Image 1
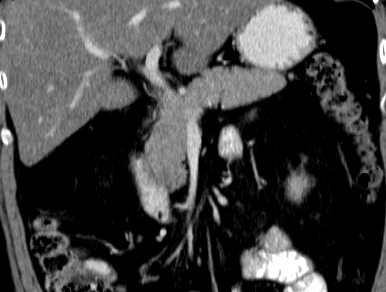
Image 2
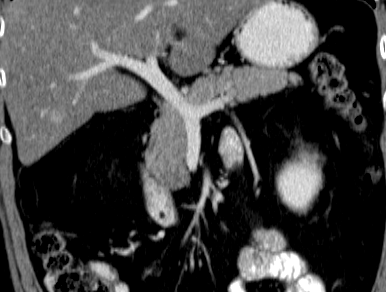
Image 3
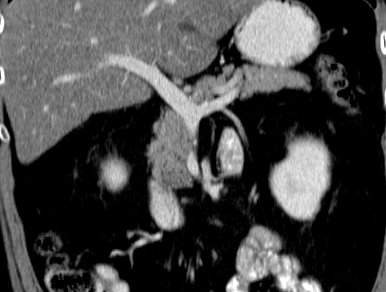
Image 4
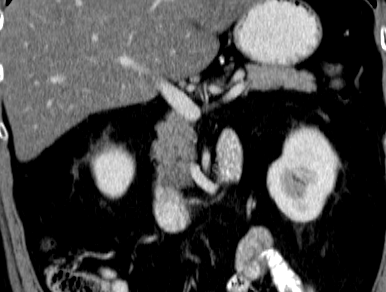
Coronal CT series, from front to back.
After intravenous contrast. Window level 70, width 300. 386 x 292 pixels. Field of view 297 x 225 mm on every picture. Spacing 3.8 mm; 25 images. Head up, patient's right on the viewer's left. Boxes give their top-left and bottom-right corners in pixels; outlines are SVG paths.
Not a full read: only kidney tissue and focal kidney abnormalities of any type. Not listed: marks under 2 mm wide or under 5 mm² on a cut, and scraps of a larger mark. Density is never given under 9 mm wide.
The left kidney comes into view on image 1. The right kidney comes into view on image 3. On image 3, right kidney x1=102 y1=160 x2=129 y2=191 and left kidney x1=269 y1=140 x2=330 y2=221. Images 1 to 4: no focal lesion recorded.
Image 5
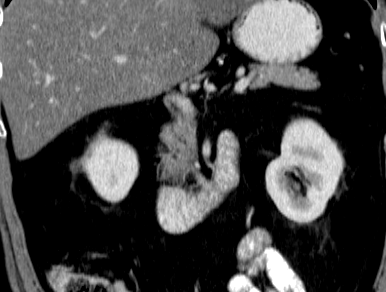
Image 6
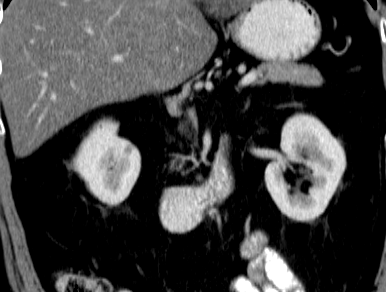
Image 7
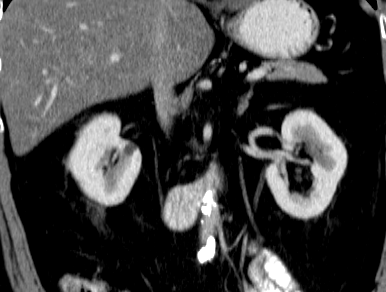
On image 7, right kidney outline M105 114L117 115L120 119V135L125 140L128 141L122 153L123 157L127 158L129 156H132L137 149L142 154L140 171L131 187L129 194L117 205H102L85 196L80 188V185L72 176L68 165L78 133L89 121Z and left kidney x1=265 y1=108 x2=349 y2=220. The right kidney shows a focal lesion that goes on past image 7.
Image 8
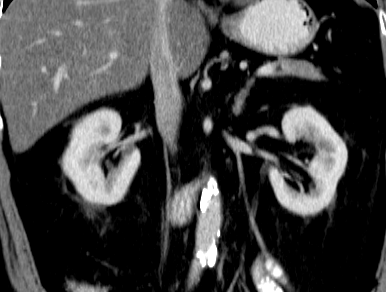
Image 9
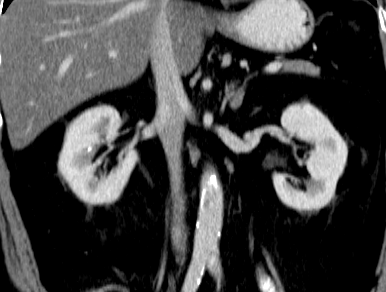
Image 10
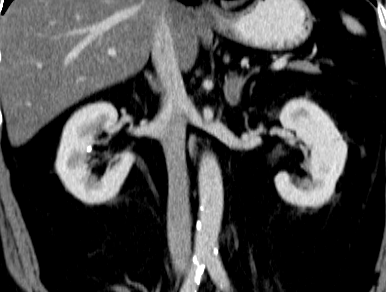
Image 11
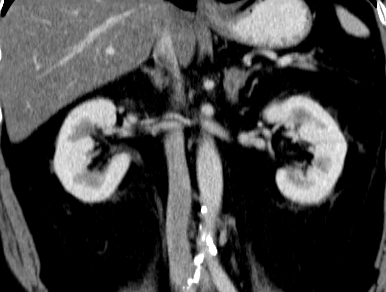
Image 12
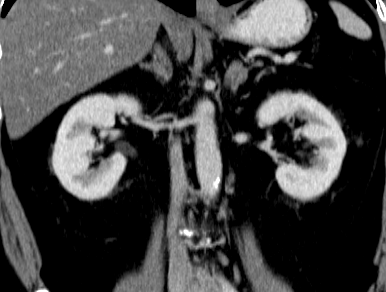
Image 10: right kidney x1=53 y1=99 x2=136 y2=207 and left kidney x1=273 y1=97 x2=350 y2=209. Focal lesion of the right kidney, anteromedial part, at the junction of the lower pole and interpolar region, 14 by 10 mm, on images 6 to 8, widest on image 7 at x1=121 y1=141 x2=139 y2=159; average density 20 HU, darker than the nearby kidney tissue (about 125 HU).
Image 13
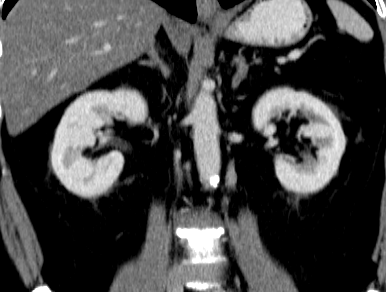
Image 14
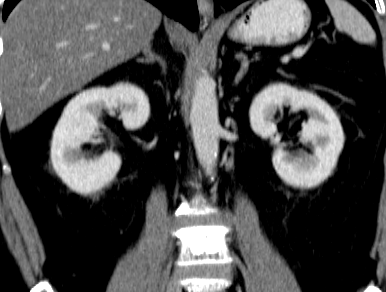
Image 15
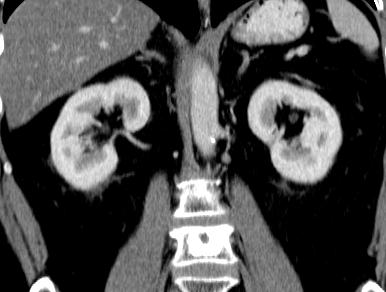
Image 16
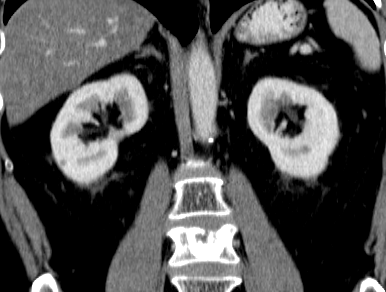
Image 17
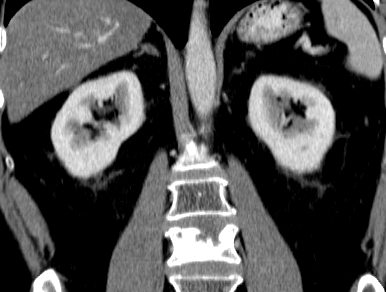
Image 17: right kidney x1=49 y1=68 x2=147 y2=180 and left kidney x1=246 y1=73 x2=336 y2=174. Focal lesion of the right kidney, posterolateral part, at the junction of the lower pole and interpolar region, 6 by 4 mm, on images 16 to 17, widest on image 16 at x1=59 y1=159 x2=67 y2=166.
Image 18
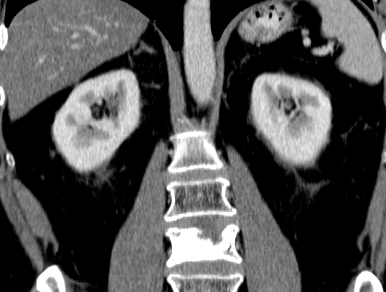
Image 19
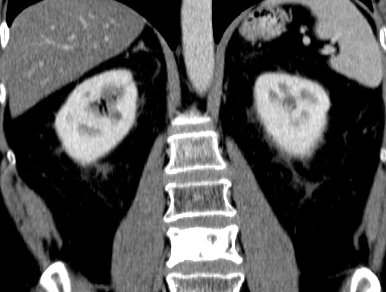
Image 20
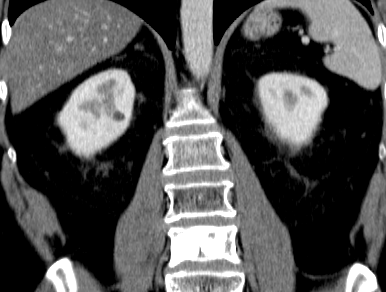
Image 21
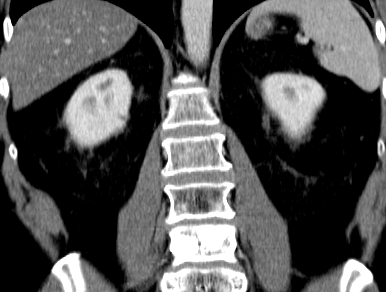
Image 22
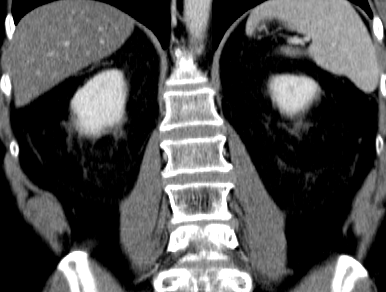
On image 22, right kidney x1=69 y1=66 x2=130 y2=141 and left kidney x1=268 y1=72 x2=320 y2=118. 9 by 8 mm focal lesion of the right kidney, posteromedial part, at the junction of the interpolar region and upper pole, on images 19 to 21, widest on image 20 at x1=112 y1=110 x2=126 y2=122.
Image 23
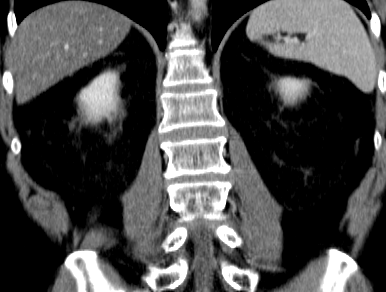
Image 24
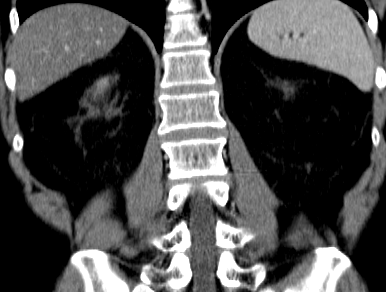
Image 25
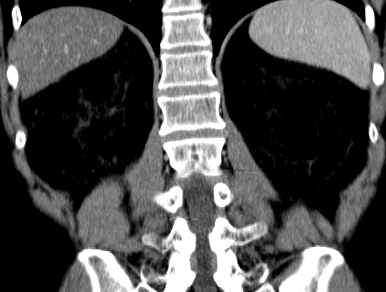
No focal lesion is marked on images 23 to 25. The left kidney ends on image 23. Right kidney: last seen on image 23.
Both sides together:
Right kidney: about 12.5 cm long, about 210 mL of kidney tissue, three marked focal lesions.
The left kidney measures about 13.5 cm from pole to pole (tissue volume about 210 mL), with no marked focal lesions.